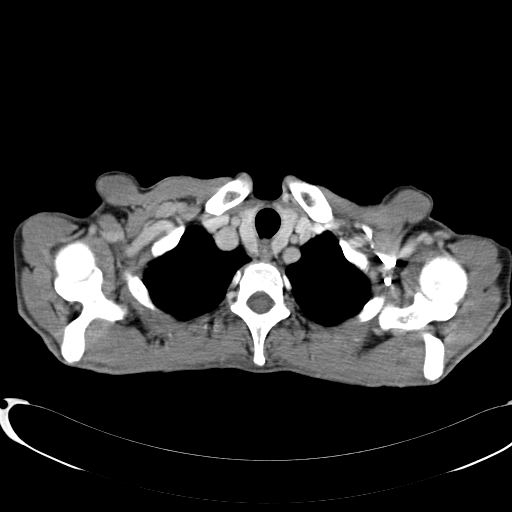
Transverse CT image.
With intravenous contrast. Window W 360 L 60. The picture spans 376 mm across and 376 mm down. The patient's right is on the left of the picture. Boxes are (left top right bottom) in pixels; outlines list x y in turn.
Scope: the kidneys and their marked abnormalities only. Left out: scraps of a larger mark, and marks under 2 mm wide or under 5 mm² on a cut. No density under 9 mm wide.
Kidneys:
This slice is roughly 24 cm above the level of the kidneys and shows no kidney.